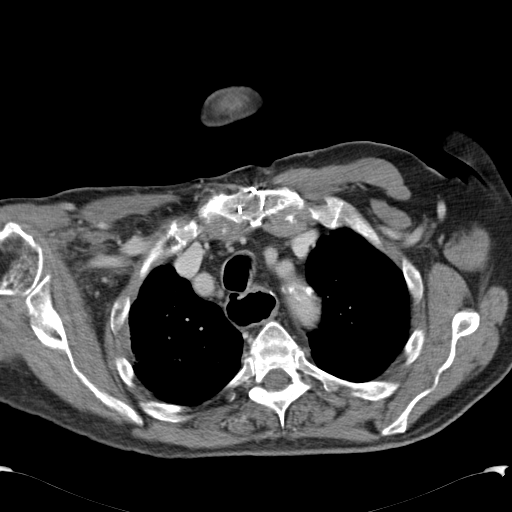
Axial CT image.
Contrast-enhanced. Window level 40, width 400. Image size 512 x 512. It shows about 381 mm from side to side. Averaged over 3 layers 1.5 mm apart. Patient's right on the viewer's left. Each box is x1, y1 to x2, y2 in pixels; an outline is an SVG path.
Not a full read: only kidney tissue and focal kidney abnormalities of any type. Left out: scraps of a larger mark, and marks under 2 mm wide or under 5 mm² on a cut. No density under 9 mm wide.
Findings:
The slice lies above the level of the kidneys, by roughly 21 cm; no kidney tissue is cut.